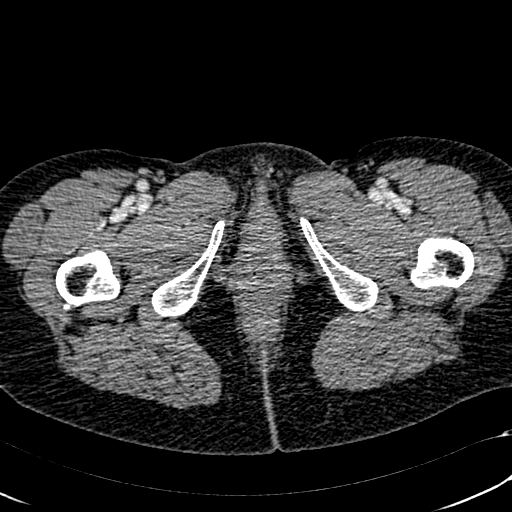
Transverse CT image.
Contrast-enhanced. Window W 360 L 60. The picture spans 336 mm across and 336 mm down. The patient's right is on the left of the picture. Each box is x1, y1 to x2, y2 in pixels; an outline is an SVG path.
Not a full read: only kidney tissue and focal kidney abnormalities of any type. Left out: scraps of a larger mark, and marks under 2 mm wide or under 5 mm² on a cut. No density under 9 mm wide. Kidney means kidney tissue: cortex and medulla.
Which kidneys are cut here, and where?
The slice lies below the level of the kidneys, by about 21 cm; no kidney tissue is cut.
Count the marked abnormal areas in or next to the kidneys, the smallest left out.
None.